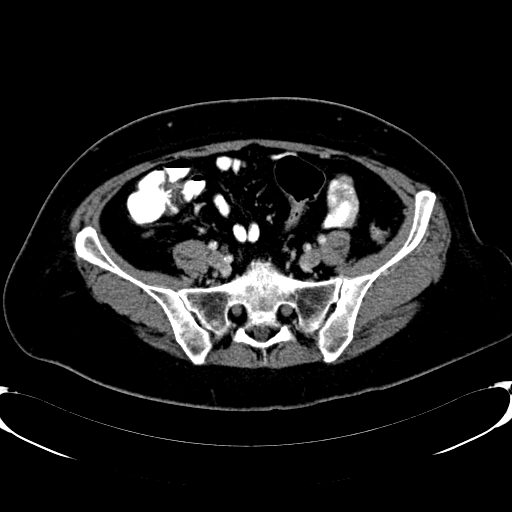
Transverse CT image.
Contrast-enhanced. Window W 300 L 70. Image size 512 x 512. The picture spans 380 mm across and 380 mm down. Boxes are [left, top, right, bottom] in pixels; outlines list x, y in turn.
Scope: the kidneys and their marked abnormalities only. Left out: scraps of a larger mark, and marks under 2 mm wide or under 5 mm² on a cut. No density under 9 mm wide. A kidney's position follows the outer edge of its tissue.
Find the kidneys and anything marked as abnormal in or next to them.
This slice is about 5 cm below the level of the kidney and shows no kidney.